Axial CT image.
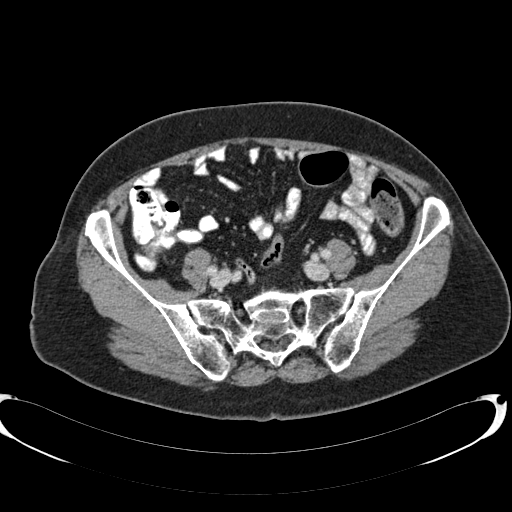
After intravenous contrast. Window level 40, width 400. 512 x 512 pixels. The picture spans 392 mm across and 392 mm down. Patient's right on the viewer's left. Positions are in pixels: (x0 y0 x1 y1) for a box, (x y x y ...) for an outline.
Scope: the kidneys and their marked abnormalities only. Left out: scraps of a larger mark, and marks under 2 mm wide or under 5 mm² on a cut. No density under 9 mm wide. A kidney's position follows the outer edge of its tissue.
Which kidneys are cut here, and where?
This slice is about 6 cm below the level of the kidneys and shows no kidney.
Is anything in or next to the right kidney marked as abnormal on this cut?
No.
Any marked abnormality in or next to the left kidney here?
No.